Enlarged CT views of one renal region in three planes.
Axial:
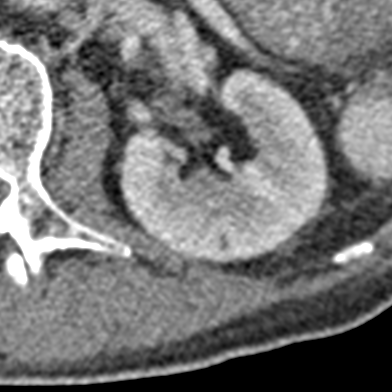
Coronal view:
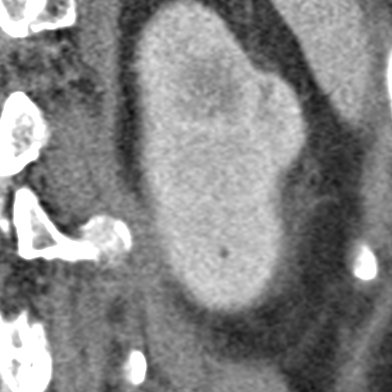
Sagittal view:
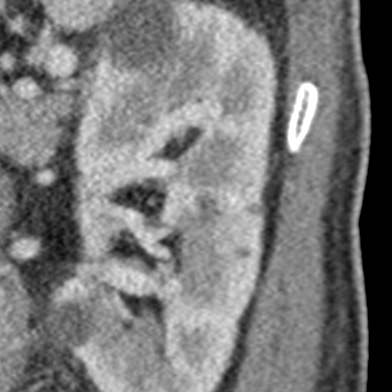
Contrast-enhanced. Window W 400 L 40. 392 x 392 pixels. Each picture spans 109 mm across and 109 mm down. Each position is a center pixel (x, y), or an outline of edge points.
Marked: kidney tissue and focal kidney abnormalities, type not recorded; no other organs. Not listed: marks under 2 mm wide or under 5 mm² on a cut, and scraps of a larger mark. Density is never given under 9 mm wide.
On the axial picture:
Left kidney tissue: outline (235, 72) (257, 72) (265, 75) (268, 80) (273, 80) (278, 88) (287, 91) (290, 97) (295, 99) (301, 108) (306, 111) (311, 129) (316, 131) (322, 145) (322, 156) (327, 158) (327, 202) (322, 205) (319, 215) (307, 227) (302, 227) (298, 234) (287, 242) (287, 245) (280, 246) (273, 251) (265, 251) (262, 256) (250, 256) (246, 259) (195, 259) (191, 256) (184, 256) (181, 251) (167, 248) (162, 240) (157, 240) (132, 215) (129, 204) (124, 202) (124, 194) (121, 188) (121, 159) (124, 153) (124, 145) (129, 143) (130, 136) (135, 133) (153, 133) (163, 136) (175, 148) (175, 169) (185, 176) (192, 176) (197, 173) (224, 176) (228, 172) (229, 166) (245, 163) (255, 149) (250, 146) (250, 139) (244, 129) (244, 124) (240, 123) (235, 115) (228, 114) (223, 108) (223, 103) (218, 101) (218, 94) (223, 91) (223, 84) (228, 76), at the level of its interpolar region.
Focal lesion of the left kidney, at center (224, 244); under 5 mm on this cut.
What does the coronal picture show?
Left kidney tissue: outline (172, 0) (194, 0) (209, 6) (254, 59) (261, 73) (264, 75) (278, 73) (280, 78) (292, 88) (301, 104) (306, 137) (300, 149) (299, 159) (290, 173) (286, 185) (286, 251) (283, 265) (264, 298) (244, 309) (208, 309) (189, 300) (181, 285) (174, 278) (173, 271) (158, 240) (152, 216) (152, 206) (144, 187) (140, 152) (140, 121) (131, 60) (154, 8) (161, 3).
Focal lesion of the left kidney, at center (224, 253); under 5 mm on this cut.
Left renal focal lesion, at center (265, 91); smaller than 5 mm in this plane.
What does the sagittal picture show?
Left kidney tissue: outline (169, 0) (193, 0) (206, 8) (244, 24) (265, 43) (277, 60) (275, 87) (272, 94) (270, 138) (267, 146) (267, 180) (264, 187) (264, 201) (260, 206) (251, 207) (248, 210) (253, 214) (264, 216) (264, 236) (259, 252) (259, 272) (256, 285) (238, 323) (235, 344) (230, 353) (225, 372) (213, 391) (101, 391) (93, 383) (87, 369) (74, 354) (74, 349) (89, 338) (88, 330) (93, 317) (79, 303) (52, 306) (48, 302) (50, 291) (54, 287) (72, 280) (83, 260) (83, 236) (80, 230) (79, 208) (82, 194) (75, 160) (75, 135) (83, 116) (84, 94) (92, 48) (96, 40) (109, 55) (110, 65) (126, 72) (153, 71) (178, 57) (173, 6).
- The left kidney has a focal lesion of 15 x 13 mm, anterior lower pole, outline (67, 303) (81, 303) (93, 315) (92, 326) (88, 333) (88, 341) (72, 350) (49, 344) (46, 341) (46, 324) (49, 318) (48, 313) (50, 308) (55, 305).
- Left renal focal lesion, outline (126, 0) (169, 0) (173, 4) (174, 23) (179, 47) (178, 59) (155, 71) (144, 73) (123, 72) (110, 66) (109, 57) (99, 40) (101, 22) (104, 15) (112, 7); cut off by the picture's edge.
- Focal lesion of the left kidney, interpolar region, at center (207, 212).
- Focal lesion of the left kidney, at center (243, 253); smaller than 5 mm in this plane.
- Left renal focal lesion, at center (254, 210); smaller than 5 mm in this plane.
The focal lesion at center (224, 244) (axial), center (224, 253) (coronal) and center (243, 253) (sagittal) is one and the same: left kidney, posterior interpolar region, under 5 mm on the axial cut.